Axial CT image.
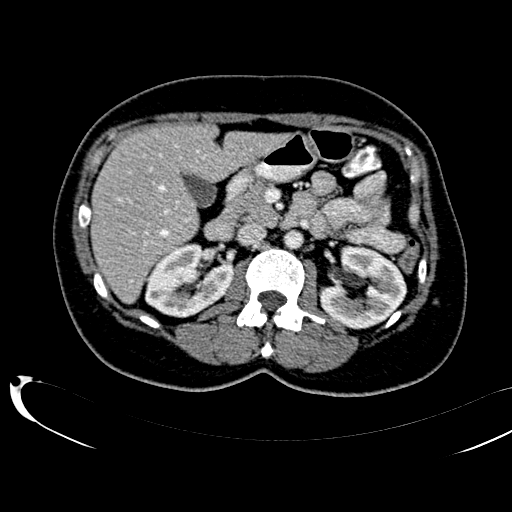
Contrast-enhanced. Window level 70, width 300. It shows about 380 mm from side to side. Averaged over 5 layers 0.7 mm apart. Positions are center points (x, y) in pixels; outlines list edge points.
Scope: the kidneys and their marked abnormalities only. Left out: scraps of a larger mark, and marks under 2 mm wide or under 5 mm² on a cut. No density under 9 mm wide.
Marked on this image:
Right kidney tissue: outline (191, 245) (200, 246) (203, 253) (195, 269) (197, 273) (196, 277) (191, 282) (183, 283) (179, 286) (176, 291) (178, 293) (186, 293) (190, 295) (195, 292) (199, 292) (201, 290) (203, 280) (211, 270) (222, 265) (231, 265) (233, 267) (233, 278) (229, 287) (224, 294) (217, 300) (187, 317) (170, 315) (152, 307) (146, 301) (146, 293) (150, 277) (156, 265) (170, 253), at the level of its interpolar region. Left kidney tissue: outline (345, 248) (370, 249) (371, 252) (376, 253) (392, 263) (400, 271) (402, 275) (402, 278) (406, 286) (406, 294) (404, 296) (404, 299) (391, 314) (388, 315) (384, 320) (376, 324) (366, 327) (349, 327) (339, 321) (336, 321) (325, 311) (321, 302) (321, 293) (324, 288) (328, 287) (336, 287) (344, 290) (347, 293) (347, 296) (350, 300) (356, 303) (363, 304) (367, 300) (366, 290) (372, 285) (373, 281) (369, 275) (367, 278) (360, 277) (356, 272) (352, 271) (344, 264) (342, 251) (347, 249); the slice crosses its interpolar region.
No focal abnormality is marked in either kidney on this image.